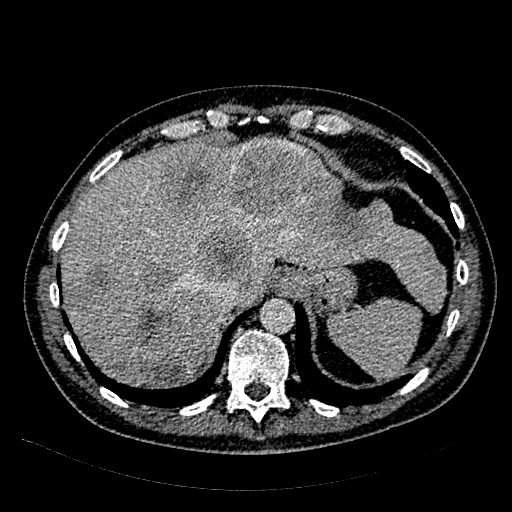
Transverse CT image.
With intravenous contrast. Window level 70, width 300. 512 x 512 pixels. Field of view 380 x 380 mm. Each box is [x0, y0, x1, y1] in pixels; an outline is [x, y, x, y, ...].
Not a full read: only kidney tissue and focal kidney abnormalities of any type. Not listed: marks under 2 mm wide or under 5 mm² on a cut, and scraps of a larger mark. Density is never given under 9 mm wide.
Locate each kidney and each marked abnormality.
The slice lies above the level of the kidneys, by about 3 cm; no kidney tissue is cut.